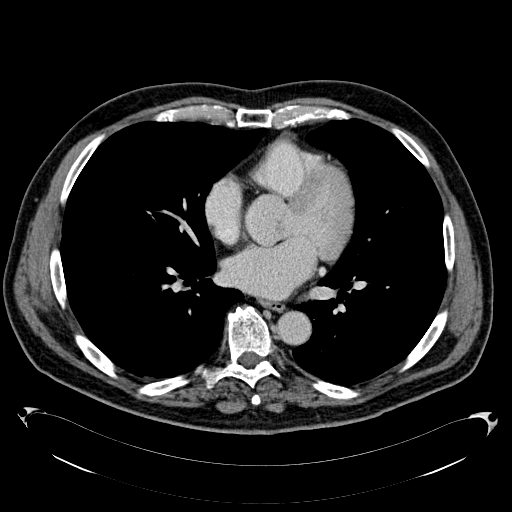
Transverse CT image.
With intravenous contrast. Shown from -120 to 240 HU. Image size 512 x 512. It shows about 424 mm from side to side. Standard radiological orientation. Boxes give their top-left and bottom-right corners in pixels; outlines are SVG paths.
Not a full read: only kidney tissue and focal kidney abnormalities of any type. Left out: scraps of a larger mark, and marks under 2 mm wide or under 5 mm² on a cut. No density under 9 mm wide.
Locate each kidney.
This slice is about 12 cm above the level of the kidney and shows no kidney.
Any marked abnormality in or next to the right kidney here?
No.
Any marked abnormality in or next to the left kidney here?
No.